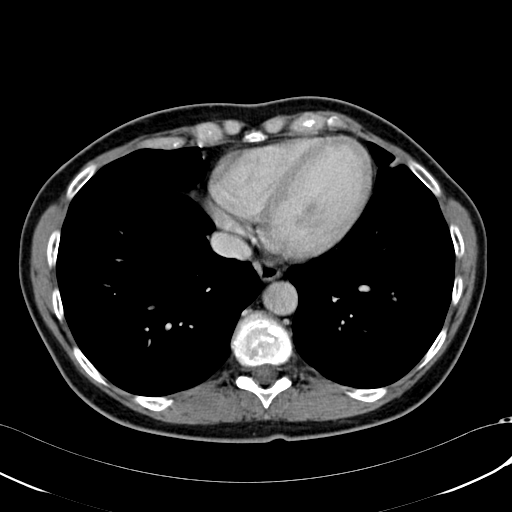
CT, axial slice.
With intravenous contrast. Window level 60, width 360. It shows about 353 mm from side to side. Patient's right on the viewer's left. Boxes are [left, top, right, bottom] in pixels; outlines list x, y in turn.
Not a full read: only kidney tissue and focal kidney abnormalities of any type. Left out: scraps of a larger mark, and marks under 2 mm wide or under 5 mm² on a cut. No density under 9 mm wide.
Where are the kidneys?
The slice lies above the level of the kidneys, by roughly 6 cm; no kidney tissue is cut.
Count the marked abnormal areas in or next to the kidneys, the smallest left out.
None.